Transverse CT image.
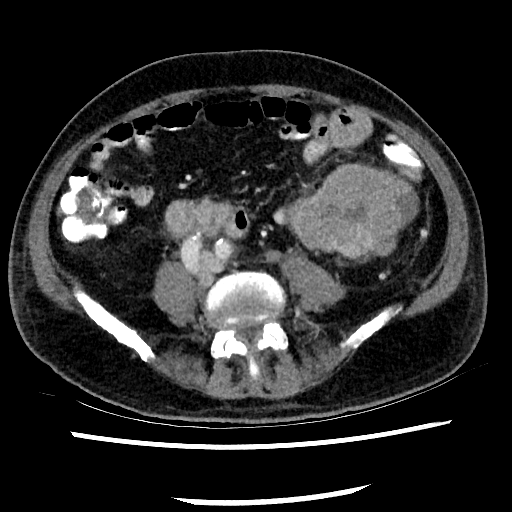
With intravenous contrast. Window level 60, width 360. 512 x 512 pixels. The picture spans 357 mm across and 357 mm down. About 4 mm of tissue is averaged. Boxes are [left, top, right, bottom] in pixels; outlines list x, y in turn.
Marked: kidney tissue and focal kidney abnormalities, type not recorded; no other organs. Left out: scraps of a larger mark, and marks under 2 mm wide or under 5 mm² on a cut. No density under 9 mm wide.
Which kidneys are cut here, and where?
No right kidney on this image. On the left, this cut meets only the abnormality; it joins the kidney tissue on other slices.
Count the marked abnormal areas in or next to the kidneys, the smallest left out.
One.
The left kidney has an abnormality of 93 mm, outline [349, 163, 367, 164, 377, 169, 393, 174, 407, 184, 418, 196, 419, 208, 417, 214, 408, 223, 401, 225, 397, 229, 396, 246, 388, 254, 372, 252, 357, 259, 347, 259, 342, 255, 330, 250, 322, 253, 314, 252, 297, 239, 289, 228, 288, 214, 296, 202, 307, 199, 330, 175, 340, 167]; about 70 HU inside.